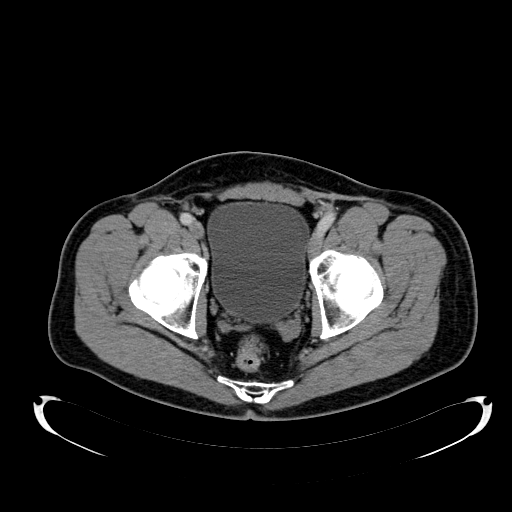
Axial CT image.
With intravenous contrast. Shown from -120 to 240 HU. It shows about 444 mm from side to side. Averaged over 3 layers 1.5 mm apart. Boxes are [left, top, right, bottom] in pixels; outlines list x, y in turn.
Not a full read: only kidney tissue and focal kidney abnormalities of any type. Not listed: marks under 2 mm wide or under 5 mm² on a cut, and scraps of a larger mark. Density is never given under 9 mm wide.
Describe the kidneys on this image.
This slice is about 15 cm below the level of the kidneys and shows no kidney.